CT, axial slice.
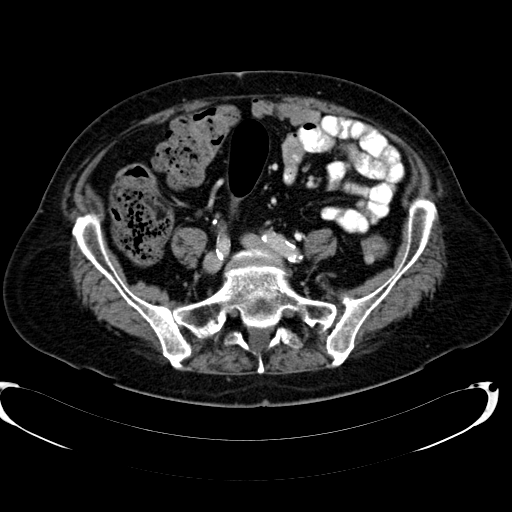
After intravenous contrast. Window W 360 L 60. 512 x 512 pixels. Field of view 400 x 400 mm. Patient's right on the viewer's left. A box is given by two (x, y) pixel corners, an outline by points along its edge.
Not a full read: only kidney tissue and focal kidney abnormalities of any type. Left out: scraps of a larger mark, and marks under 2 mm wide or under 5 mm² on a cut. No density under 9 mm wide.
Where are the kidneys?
The slice lies below the level of the kidneys, by about 3 cm; no kidney tissue is cut.
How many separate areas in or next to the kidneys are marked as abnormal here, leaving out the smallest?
None.